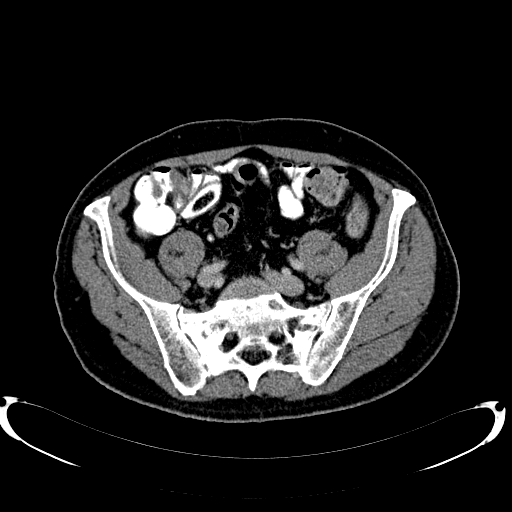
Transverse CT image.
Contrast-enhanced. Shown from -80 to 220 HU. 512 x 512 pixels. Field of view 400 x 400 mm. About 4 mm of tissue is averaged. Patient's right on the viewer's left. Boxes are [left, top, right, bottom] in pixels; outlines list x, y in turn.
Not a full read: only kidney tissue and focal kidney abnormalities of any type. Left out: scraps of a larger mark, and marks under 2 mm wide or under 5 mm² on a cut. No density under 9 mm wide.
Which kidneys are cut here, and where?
The slice lies below the level of the kidneys, by about 8 cm; no kidney tissue is cut.
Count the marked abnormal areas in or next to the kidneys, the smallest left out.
None.